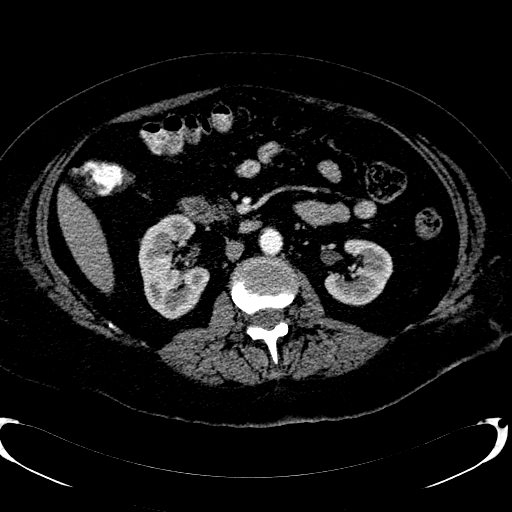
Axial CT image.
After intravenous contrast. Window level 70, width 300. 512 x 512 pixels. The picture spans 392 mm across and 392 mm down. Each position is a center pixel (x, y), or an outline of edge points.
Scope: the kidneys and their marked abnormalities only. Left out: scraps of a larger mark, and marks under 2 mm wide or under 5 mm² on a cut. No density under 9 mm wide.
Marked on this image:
Right kidney tissue: outline (172, 215) (180, 215) (186, 217) (195, 225) (195, 230) (192, 237) (188, 240) (177, 240) (171, 248) (171, 266) (180, 271) (186, 271) (194, 267) (201, 268) (206, 270) (209, 274) (207, 285) (204, 288) (194, 308) (189, 313) (178, 319) (169, 319) (151, 306) (145, 294) (145, 288) (140, 272) (139, 260) (140, 245) (145, 231) (152, 224). Left kidney tissue: outline (359, 239) (377, 243) (390, 252) (392, 257) (392, 274) (387, 282) (384, 291) (379, 296) (370, 303) (361, 306) (350, 306) (340, 302) (330, 295) (325, 287) (325, 279) (331, 273) (344, 276) (344, 279) (346, 281) (352, 281) (358, 277) (358, 275) (355, 272) (357, 268) (363, 265) (363, 258) (359, 254) (357, 256) (352, 256) (344, 248) (346, 241), at the level of its middle third.
No focal abnormality is marked in either kidney on this image.